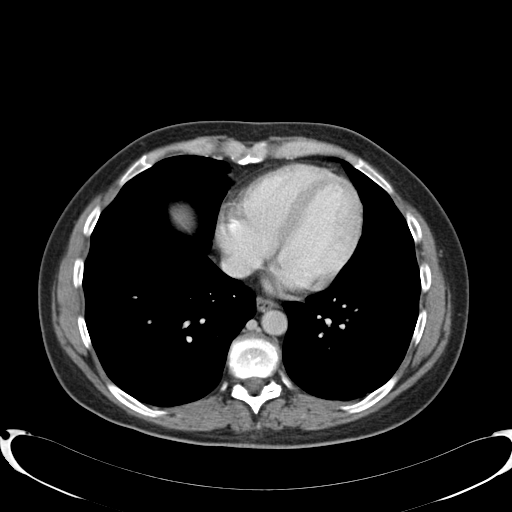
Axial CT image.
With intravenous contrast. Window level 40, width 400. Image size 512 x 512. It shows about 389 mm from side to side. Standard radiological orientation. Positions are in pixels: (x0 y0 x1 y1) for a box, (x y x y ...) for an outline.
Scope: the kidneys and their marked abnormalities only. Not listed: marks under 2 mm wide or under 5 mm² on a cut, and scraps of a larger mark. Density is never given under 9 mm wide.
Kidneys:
This slice is roughly 7 cm above the level of the kidneys and shows no kidney.